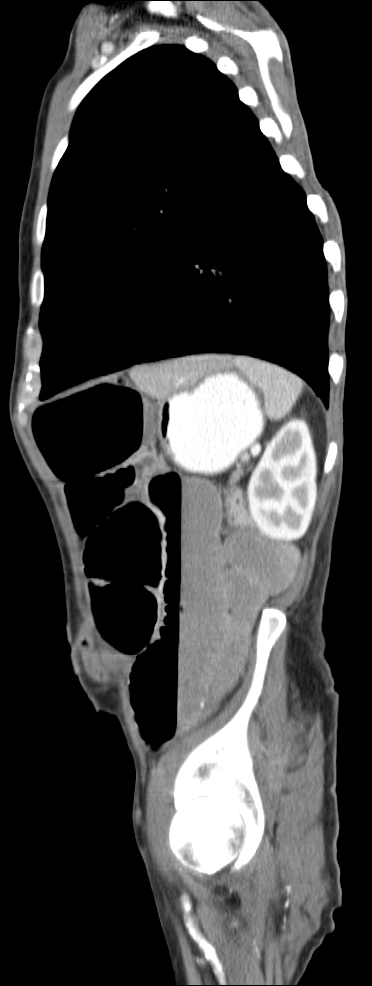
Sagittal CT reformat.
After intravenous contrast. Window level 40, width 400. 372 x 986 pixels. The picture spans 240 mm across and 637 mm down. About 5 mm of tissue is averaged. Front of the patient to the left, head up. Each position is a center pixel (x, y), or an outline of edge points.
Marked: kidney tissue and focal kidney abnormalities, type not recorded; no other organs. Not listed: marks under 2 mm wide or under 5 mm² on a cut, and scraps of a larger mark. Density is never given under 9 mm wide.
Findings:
Left kidney tissue: outline (294, 420) (302, 421) (308, 427) (317, 466) (317, 494) (309, 526) (302, 536) (296, 539) (275, 539) (261, 531) (251, 515) (248, 502) (248, 487) (252, 474) (268, 445) (285, 426).
No focal lesion is recorded in the left kidney on this cut.